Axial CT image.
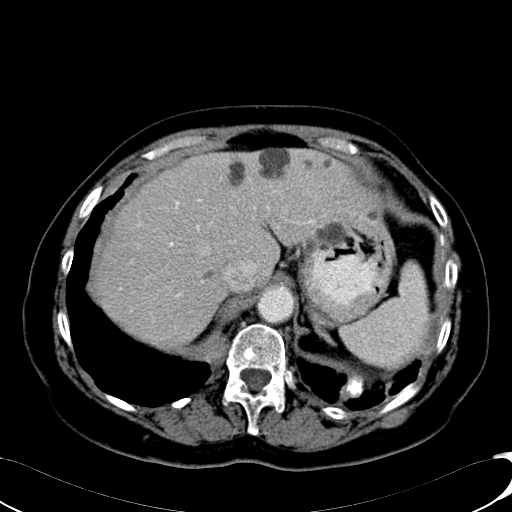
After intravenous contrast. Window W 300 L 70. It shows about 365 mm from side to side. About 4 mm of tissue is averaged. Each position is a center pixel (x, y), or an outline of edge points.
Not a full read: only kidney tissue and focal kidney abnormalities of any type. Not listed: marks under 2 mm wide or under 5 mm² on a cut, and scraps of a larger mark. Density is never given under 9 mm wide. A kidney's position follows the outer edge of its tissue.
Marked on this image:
This slice is less than 3 cm above the level of the kidneys and shows no kidney.